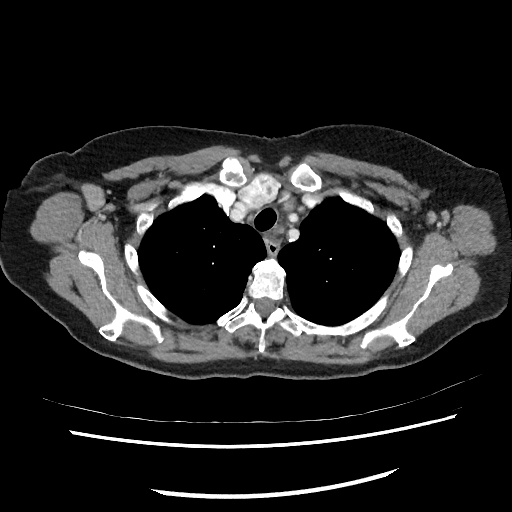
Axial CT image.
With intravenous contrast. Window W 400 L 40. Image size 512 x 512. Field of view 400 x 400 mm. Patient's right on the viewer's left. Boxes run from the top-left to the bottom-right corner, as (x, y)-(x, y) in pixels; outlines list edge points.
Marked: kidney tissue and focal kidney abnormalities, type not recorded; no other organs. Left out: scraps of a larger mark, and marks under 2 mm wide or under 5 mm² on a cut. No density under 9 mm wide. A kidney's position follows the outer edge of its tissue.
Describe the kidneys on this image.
No kidney is on this slice, which lies roughly 20 cm above the level of the kidneys.